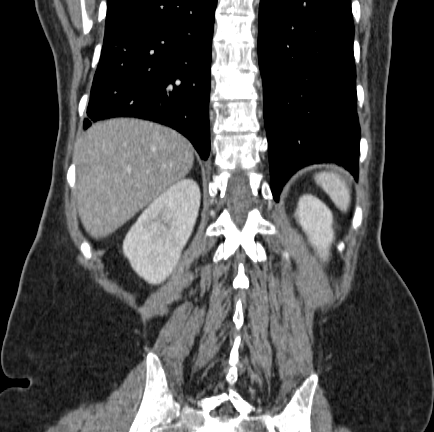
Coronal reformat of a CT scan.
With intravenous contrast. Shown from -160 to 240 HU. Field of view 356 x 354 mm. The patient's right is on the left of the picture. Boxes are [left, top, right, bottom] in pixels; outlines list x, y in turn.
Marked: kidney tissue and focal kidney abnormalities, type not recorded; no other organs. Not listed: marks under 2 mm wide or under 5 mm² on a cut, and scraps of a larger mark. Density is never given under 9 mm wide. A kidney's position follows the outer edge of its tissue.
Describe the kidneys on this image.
The right renal parenchyma is at [121, 177, 202, 284]. Left kidney tissue: [295, 194, 335, 259].
No abnormality is recorded in either kidney on this cut.